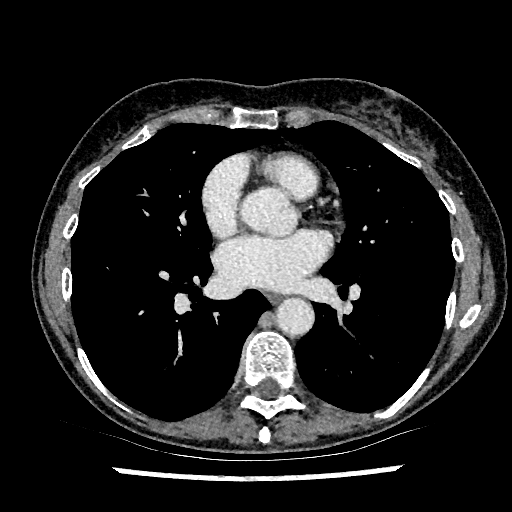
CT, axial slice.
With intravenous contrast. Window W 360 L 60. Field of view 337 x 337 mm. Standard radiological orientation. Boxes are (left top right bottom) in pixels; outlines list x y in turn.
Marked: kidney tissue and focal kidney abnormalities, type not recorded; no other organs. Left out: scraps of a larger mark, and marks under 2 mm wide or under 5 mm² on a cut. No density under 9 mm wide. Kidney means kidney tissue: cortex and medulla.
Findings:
The slice lies above the level of the kidneys, by roughly 11 cm; no kidney tissue is cut.